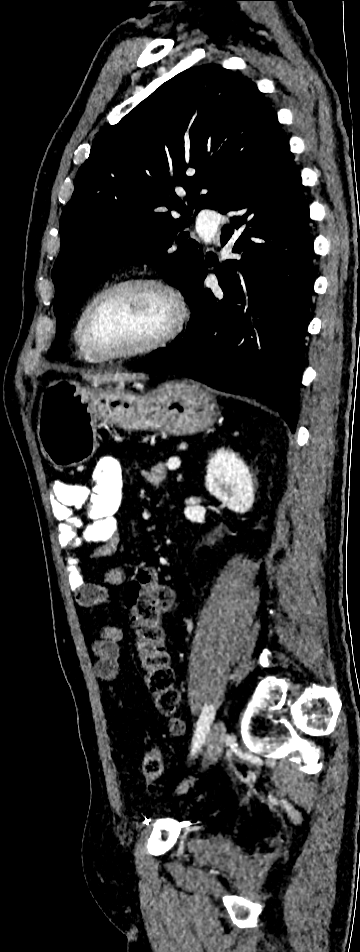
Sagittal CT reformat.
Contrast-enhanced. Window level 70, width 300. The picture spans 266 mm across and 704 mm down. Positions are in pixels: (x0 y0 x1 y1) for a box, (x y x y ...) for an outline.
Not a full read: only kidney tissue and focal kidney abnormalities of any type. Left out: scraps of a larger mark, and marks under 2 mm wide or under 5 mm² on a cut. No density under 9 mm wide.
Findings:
Left kidney tissue: (203 448 256 516).
The left kidney shows no marked focal abnormality here.